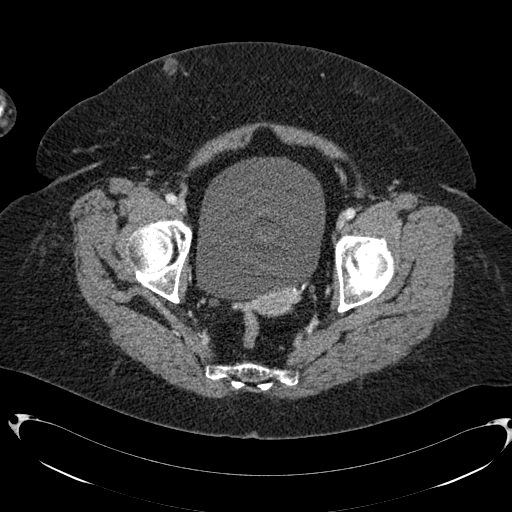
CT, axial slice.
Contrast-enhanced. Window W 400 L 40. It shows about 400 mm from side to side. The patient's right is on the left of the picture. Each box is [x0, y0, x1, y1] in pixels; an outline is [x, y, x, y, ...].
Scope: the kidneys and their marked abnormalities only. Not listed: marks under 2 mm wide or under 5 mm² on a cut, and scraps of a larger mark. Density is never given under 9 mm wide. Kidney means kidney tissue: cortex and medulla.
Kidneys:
This slice is roughly 11 cm below the level of the kidneys and shows no kidney.